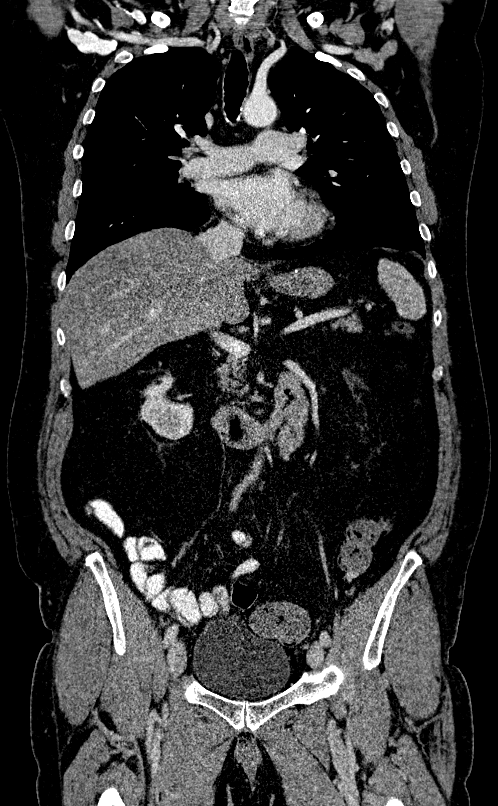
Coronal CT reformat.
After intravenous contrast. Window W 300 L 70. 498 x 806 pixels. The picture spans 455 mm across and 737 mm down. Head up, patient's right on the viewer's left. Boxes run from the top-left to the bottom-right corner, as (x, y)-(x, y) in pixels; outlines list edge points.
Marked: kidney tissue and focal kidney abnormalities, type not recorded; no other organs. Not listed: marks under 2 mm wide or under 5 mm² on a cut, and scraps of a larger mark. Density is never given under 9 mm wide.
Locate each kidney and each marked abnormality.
Right kidney tissue: outline (161, 377) (170, 377) (174, 381) (174, 384) (167, 392) (168, 397) (166, 399) (176, 404) (191, 405) (194, 410) (194, 421) (192, 425) (192, 430) (189, 434) (177, 440) (169, 440) (160, 436) (140, 416) (141, 405) (146, 397) (145, 392) (149, 386) (156, 384) (158, 382) (158, 379). No left kidney on this image.
No focal abnormality is recorded in the right kidney on this cut.